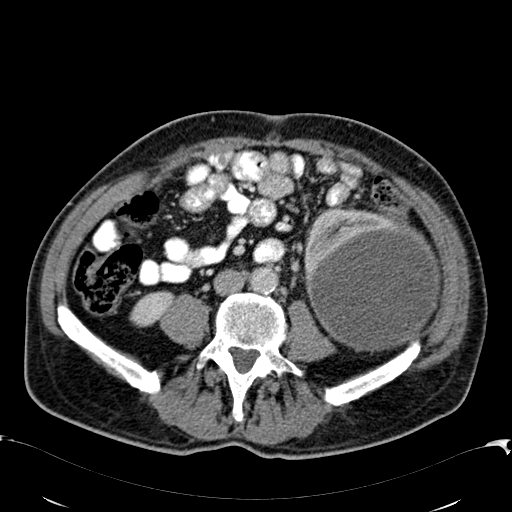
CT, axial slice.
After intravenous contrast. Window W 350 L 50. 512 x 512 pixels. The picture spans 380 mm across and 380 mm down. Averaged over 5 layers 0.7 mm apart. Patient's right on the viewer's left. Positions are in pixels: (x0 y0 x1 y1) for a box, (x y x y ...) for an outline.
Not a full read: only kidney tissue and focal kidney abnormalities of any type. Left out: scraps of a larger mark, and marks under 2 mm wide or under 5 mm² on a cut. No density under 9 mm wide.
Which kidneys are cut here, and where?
Right kidney (129 290 176 327), at the level of its lower pole. Left kidney tissue: outline (330 211 352 211 381 217 393 224 372 228 356 235 353 235 332 248 314 265 307 286 306 268 308 238 313 227 321 217).
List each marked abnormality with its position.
- 10.2 x 9.4 cm focal lesion of the left kidney, outline (392 224 407 226 418 231 428 242 428 245 433 253 433 257 438 267 438 303 436 309 430 322 423 331 417 337 402 345 383 350 363 350 346 346 335 341 326 332 311 305 307 290 312 268 314 264 331 248 350 236 371 228); attenuation near 20 HU, darker than the nearby kidney tissue (about 85 HU).
No focal abnormality is marked in the right kidney on this image.